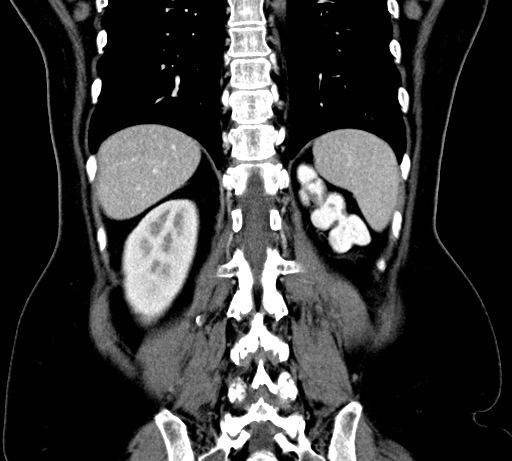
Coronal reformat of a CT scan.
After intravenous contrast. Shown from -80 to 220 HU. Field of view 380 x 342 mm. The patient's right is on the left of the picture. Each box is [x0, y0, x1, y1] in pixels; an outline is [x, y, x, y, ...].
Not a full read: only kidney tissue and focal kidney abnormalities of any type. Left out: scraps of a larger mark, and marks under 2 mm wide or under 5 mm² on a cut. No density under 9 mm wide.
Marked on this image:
Right kidney tissue: outline [180, 199, 190, 200, 198, 208, 200, 221, 198, 227, 200, 234, 197, 238, 194, 258, 185, 276, 182, 287, 168, 309, 155, 320, 144, 322, 131, 312, 131, 309, 124, 297, 124, 288, 122, 285, 124, 243, 130, 232, 136, 227, 142, 218, 153, 208, 168, 200]. No left kidney on this image.
No focal abnormality is marked in the right kidney on this image.